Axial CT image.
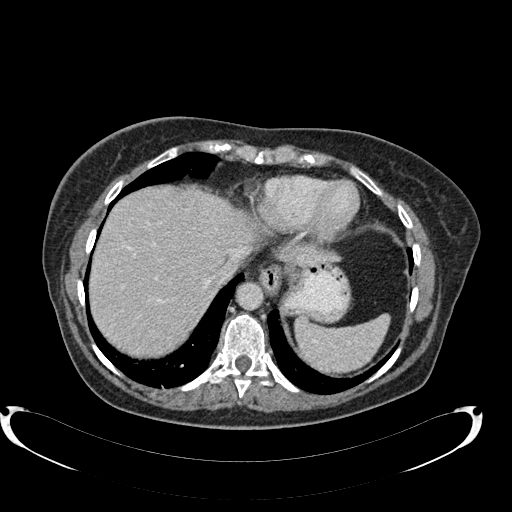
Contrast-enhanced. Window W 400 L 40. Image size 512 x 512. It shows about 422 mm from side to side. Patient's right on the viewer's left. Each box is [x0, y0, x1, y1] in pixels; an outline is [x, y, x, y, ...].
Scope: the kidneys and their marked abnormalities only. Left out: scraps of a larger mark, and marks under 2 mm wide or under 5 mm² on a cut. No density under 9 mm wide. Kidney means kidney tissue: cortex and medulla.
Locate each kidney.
This slice is about 4 cm above the level of the kidneys and shows no kidney.
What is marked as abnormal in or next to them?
None.